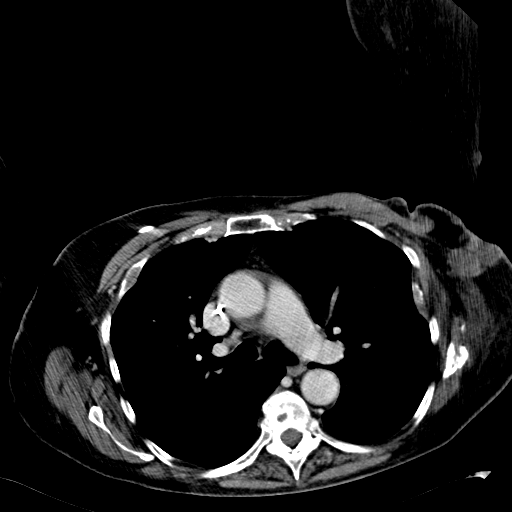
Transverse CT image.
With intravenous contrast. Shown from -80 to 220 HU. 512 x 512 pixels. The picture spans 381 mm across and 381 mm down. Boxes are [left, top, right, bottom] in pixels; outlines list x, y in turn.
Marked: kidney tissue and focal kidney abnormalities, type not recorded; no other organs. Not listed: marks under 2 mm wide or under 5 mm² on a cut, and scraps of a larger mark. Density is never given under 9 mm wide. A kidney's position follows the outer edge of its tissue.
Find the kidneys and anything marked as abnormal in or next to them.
This slice is about 12 cm above the level of the kidneys and shows no kidney.